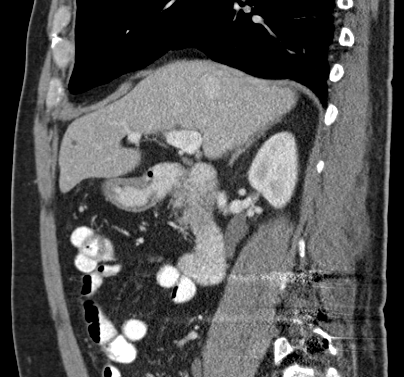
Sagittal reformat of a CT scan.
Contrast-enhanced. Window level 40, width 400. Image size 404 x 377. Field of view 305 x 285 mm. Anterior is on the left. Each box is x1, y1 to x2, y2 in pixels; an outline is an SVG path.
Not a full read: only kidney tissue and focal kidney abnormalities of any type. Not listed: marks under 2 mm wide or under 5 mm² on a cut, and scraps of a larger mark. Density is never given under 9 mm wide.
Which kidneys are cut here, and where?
Right kidney tissue: outline M281 132H289L295 140L297 147L298 179L289 202L282 207L275 208L267 201L262 193L257 191L252 186L247 177L250 166L256 154L264 143L274 135Z.
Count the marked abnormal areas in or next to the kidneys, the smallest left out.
None.
No focal abnormality is marked in the right kidney on this image.